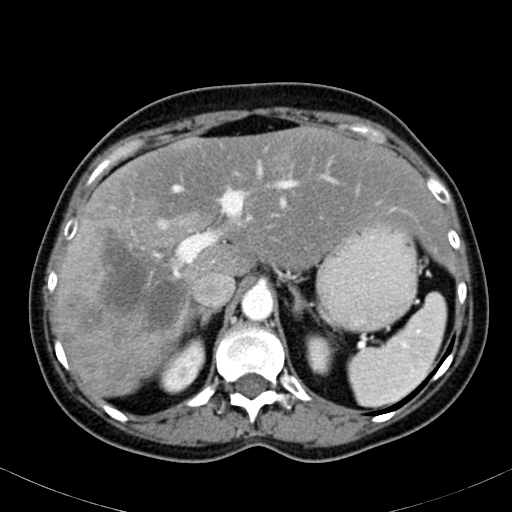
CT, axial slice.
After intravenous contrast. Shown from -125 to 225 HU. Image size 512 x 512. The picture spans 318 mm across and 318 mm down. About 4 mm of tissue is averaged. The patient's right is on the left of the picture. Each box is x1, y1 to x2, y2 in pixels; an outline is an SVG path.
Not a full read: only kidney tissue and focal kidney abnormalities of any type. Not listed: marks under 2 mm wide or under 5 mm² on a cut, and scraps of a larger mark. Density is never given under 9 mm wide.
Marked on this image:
Right kidney tissue: outline M194 341L201 342L205 354V361L201 370L192 382L182 391L169 392L165 390L162 385V374L166 368L174 362Z; the slice crosses its upper pole. Left kidney tissue: outline M310 337H322L327 341L329 345V365L328 369L326 371L323 372L315 371L310 363L309 348L307 344V341Z, cut through its upper pole.
No abnormality is recorded in either kidney on this cut.